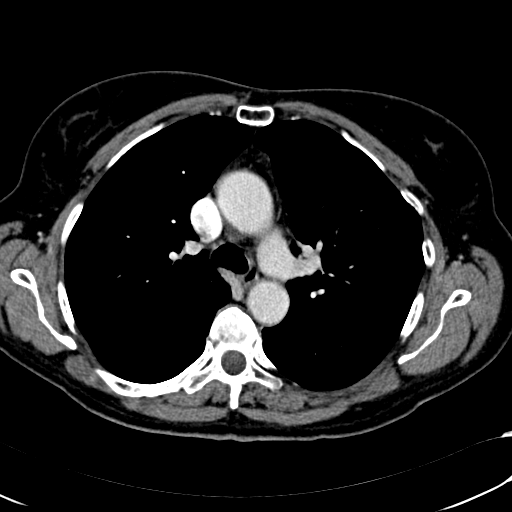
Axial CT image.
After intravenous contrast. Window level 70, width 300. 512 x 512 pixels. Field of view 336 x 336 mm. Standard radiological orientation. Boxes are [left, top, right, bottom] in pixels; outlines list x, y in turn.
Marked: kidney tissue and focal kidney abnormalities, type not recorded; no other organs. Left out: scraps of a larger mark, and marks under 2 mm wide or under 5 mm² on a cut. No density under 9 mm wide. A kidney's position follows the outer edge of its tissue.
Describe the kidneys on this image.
No kidney is on this slice, which lies roughly 17 cm above the level of the kidneys.